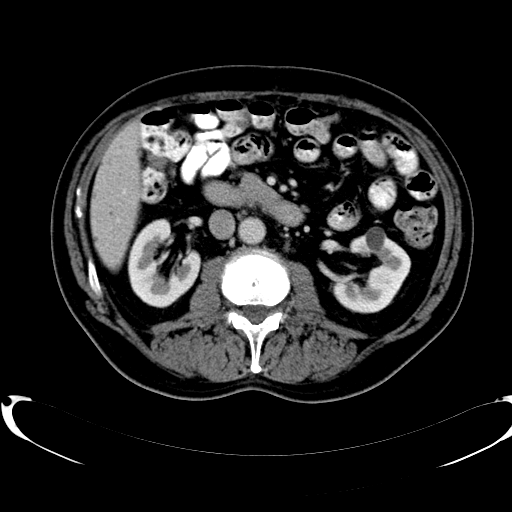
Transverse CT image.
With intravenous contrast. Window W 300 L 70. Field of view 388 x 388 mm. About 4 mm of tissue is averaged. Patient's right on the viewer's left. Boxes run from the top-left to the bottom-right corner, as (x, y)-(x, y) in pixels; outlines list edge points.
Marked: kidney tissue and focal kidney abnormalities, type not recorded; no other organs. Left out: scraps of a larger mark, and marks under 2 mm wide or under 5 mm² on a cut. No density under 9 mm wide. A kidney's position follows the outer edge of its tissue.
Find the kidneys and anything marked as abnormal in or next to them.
Right kidney (127, 218)-(203, 309), cut through its mid portion. Left kidney tissue: outline (365, 235) (367, 238) (367, 243) (372, 250) (378, 250) (382, 246) (384, 239) (386, 237) (399, 245) (406, 252) (406, 254) (411, 260) (409, 274) (401, 286) (399, 292) (386, 307) (376, 312) (359, 312) (342, 305) (338, 302) (335, 297) (333, 290) (333, 286) (335, 284) (353, 284) (360, 286) (364, 285) (371, 276) (372, 272) (379, 265) (379, 259) (374, 254) (361, 255) (360, 253) (353, 251) (351, 247) (352, 242), cut through its mid portion.
- Abnormality of the left kidney, anterior part, 1.8 x 1.4 cm, at (365, 226)-(386, 252); mean about 15 HU, near water density, lower than the kidney tissue beside it (about 110 HU).
The right kidney shows no marked abnormality here.